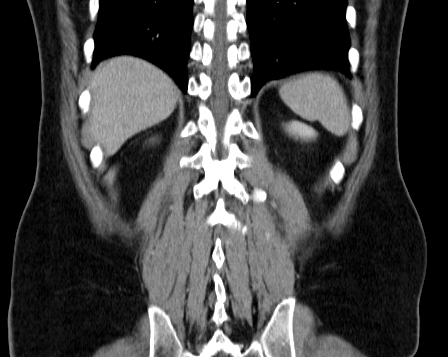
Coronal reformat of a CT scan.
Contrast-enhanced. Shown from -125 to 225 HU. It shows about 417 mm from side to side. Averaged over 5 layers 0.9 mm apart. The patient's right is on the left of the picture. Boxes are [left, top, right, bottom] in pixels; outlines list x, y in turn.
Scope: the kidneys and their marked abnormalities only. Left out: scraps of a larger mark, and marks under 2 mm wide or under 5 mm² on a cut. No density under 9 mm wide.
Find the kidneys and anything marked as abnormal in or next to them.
The right kidney is barely touched by this cut. Left kidney tissue: [284, 119, 318, 143].
No abnormality is recorded in the left kidney on this cut.